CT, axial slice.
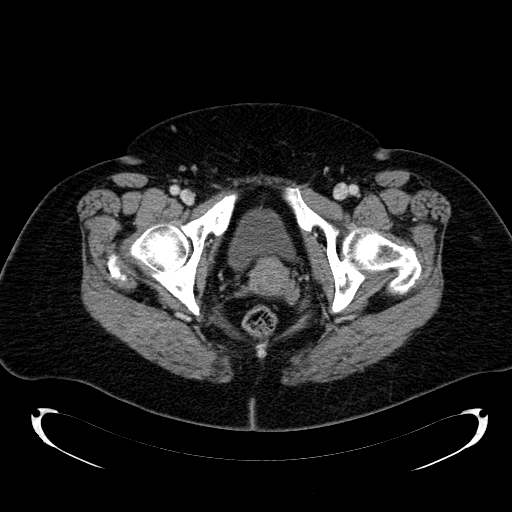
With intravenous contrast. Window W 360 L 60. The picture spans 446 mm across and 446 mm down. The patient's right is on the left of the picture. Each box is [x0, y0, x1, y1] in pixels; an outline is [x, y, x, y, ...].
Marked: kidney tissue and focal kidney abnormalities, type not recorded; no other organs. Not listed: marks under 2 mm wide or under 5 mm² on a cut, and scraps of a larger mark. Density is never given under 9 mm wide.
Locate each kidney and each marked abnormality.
The slice lies below the level of the kidneys, by about 16 cm; no kidney tissue is cut.